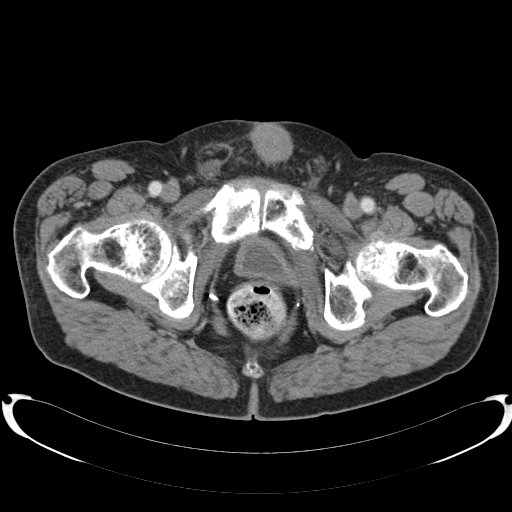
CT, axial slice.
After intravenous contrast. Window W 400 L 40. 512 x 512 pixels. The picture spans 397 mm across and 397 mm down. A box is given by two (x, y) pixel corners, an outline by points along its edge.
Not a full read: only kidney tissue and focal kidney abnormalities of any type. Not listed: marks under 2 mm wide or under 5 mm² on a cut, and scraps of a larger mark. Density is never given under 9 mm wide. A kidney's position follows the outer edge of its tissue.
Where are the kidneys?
No kidney is on this slice, which lies roughly 18 cm below the level of the kidneys.
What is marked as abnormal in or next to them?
None.